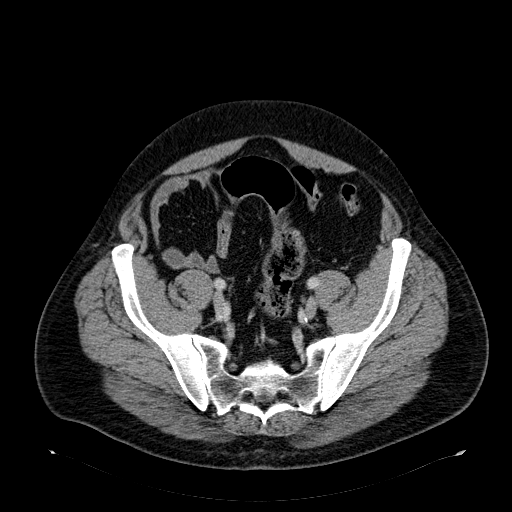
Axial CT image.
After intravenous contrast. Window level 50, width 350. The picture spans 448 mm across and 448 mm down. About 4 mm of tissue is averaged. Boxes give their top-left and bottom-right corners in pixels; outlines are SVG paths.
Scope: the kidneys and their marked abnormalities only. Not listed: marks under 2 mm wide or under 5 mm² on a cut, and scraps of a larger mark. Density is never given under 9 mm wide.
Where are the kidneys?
The slice lies below the level of the kidneys, by roughly 12 cm; no kidney tissue is cut.
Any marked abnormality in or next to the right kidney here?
No.
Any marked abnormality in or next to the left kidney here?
No.